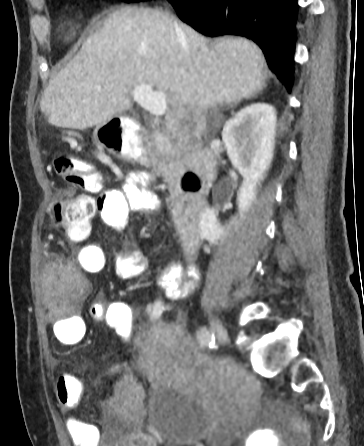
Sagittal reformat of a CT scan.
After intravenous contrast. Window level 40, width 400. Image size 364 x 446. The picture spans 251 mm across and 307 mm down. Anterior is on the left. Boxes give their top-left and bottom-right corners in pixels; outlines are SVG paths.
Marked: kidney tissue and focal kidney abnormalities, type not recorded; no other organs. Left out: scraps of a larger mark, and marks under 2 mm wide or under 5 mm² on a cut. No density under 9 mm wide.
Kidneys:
Right kidney tissue: in two parts, outline M206 211H213L217 215V220L219 225L224 228V232L220 236V238L214 242L206 241L202 238L201 235V223Z and outline M258 102H265L272 106L276 113L277 125L275 135V146L272 153L271 164L269 166V169L263 180L256 188L253 199L247 207L239 210L237 198L243 186L244 179L234 168L231 162V157L228 148L223 139V129L225 124L234 114L245 107Z.
No focal abnormality is marked in the right kidney on this image.